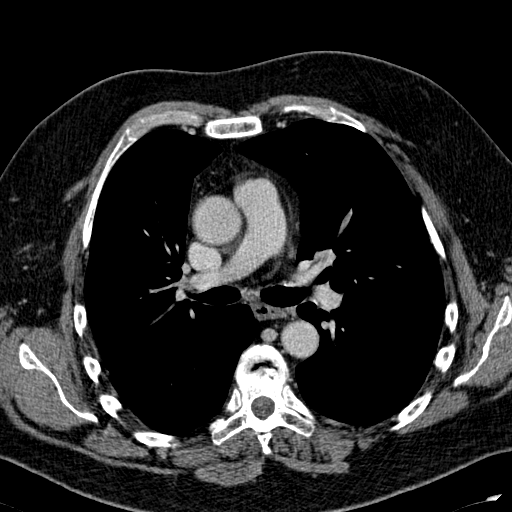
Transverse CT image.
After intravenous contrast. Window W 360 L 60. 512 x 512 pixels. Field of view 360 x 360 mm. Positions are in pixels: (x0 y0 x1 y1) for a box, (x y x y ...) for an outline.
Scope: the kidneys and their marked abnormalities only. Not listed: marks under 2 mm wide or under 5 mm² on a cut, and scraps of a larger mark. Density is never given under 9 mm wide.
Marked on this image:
No kidney is on this slice, which lies roughly 15 cm above the level of the kidneys.